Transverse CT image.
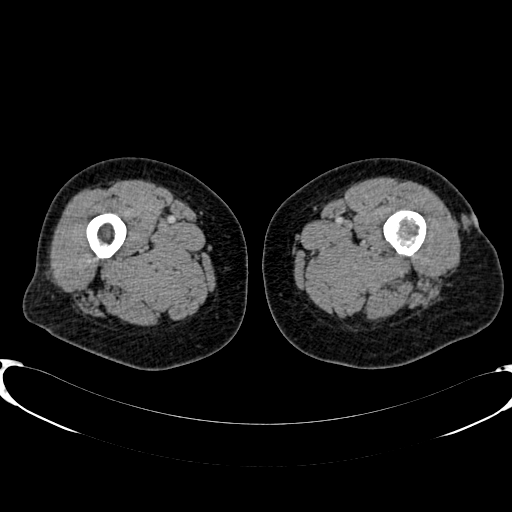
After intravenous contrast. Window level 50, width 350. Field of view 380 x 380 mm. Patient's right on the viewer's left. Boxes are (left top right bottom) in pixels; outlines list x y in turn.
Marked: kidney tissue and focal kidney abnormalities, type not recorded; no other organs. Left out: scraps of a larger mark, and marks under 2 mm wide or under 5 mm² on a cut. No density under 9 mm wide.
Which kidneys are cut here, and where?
No kidney is on this slice, which lies roughly 28 cm below the level of the kidneys.
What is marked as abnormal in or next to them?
None.